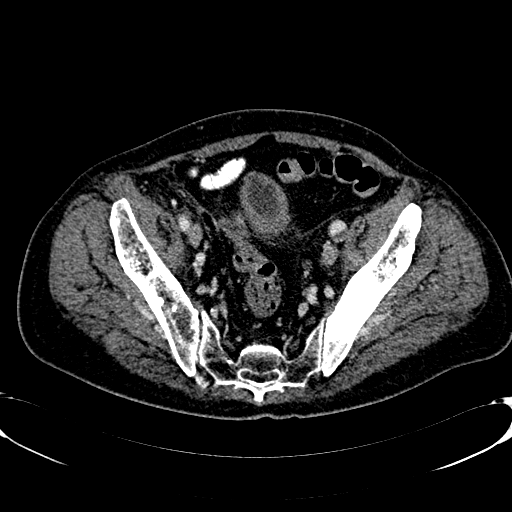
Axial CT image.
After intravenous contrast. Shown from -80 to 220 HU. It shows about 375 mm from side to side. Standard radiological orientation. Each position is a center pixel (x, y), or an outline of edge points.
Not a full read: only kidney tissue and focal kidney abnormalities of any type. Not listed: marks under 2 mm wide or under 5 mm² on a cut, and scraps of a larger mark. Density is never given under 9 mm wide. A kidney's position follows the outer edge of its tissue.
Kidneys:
The slice lies below the level of the kidneys, by about 12 cm; no kidney tissue is cut.